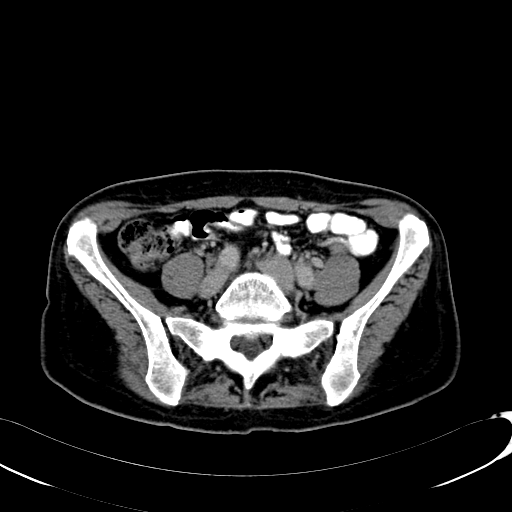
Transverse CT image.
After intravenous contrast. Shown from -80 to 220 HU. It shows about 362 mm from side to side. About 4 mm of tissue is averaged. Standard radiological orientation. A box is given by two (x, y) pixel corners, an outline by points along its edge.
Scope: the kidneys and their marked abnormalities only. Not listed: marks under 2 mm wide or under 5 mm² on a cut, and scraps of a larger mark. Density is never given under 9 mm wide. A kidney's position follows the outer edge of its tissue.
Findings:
The slice lies below the level of the kidneys, by about 7 cm; no kidney tissue is cut.